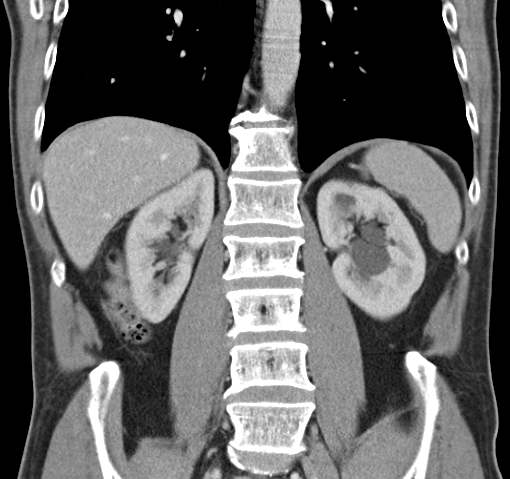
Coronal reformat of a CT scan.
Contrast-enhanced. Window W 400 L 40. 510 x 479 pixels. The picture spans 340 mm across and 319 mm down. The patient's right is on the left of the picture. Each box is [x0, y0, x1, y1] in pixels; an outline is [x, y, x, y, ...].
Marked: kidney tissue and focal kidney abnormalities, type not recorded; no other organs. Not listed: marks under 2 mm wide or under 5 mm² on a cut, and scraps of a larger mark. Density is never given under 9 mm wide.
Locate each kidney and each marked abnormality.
Right kidney tissue: [124, 167, 216, 326]. The left renal parenchyma is at [315, 178, 428, 321].
| Finding | Site and notes | Size | Density | Location |
|---|---|---|---|---|
| focal abnormality, left kidney | upper pole | 12 by 8 mm | - | [335, 194, 355, 207] |
| focal abnormality, left kidney | marked on only a few slices | - | - | point (371, 270) |
No focal abnormality is recorded in the right kidney on this cut.